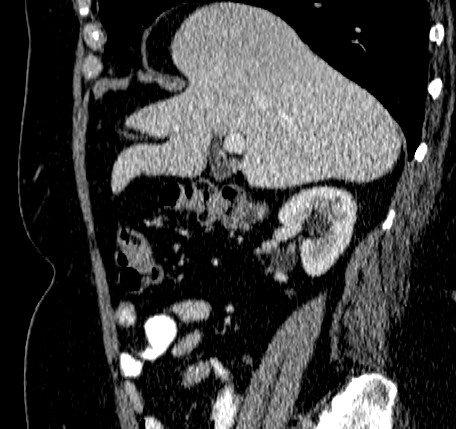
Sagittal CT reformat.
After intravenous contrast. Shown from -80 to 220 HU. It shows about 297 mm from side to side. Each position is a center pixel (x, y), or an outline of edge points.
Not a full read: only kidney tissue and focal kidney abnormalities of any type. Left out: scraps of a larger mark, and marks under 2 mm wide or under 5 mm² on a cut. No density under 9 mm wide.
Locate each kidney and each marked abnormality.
Right kidney tissue: outline (321, 185) (331, 185) (333, 187) (339, 187) (341, 189) (344, 189) (350, 194) (353, 199) (356, 205) (356, 214) (352, 237) (344, 253) (326, 272) (324, 272) (318, 277) (311, 277) (305, 271) (302, 262) (302, 245) (306, 240) (314, 240) (326, 231) (328, 229) (328, 223) (325, 218) (317, 212) (310, 212) (302, 221) (301, 228) (295, 228) (290, 230) (288, 228) (285, 228) (281, 221) (281, 210) (284, 205) (295, 194) (299, 194) (303, 189) (319, 187).
No focal abnormality is marked in the right kidney on this image.